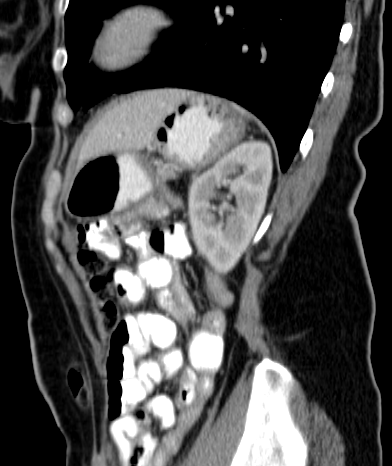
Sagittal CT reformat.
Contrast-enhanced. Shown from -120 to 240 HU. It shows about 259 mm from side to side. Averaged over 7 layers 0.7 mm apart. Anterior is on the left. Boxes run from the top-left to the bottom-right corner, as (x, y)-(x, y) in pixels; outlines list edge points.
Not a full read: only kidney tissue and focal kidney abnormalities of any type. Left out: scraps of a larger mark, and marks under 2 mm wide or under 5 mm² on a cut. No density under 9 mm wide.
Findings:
The left renal parenchyma is at (186, 139)-(274, 275).
No lesion is recorded in the left kidney on this cut.